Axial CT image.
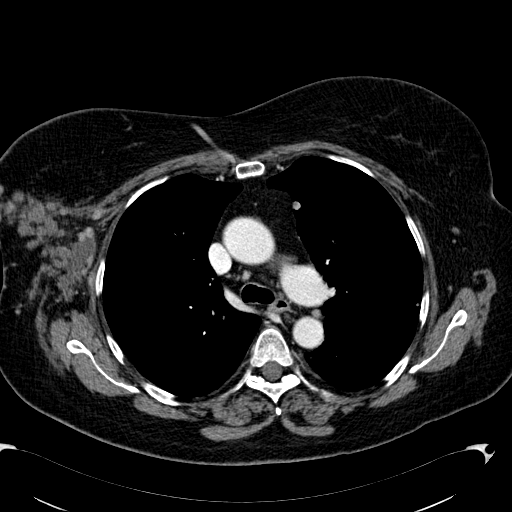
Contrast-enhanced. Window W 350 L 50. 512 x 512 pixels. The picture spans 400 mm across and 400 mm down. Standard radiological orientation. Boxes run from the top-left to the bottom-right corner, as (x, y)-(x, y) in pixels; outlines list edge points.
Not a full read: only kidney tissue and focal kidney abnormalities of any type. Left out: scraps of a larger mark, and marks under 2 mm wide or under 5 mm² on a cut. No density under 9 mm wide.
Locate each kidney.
No kidney is on this slice, which lies about 15 cm above the level of the kidneys.
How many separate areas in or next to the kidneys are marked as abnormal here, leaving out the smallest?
None.